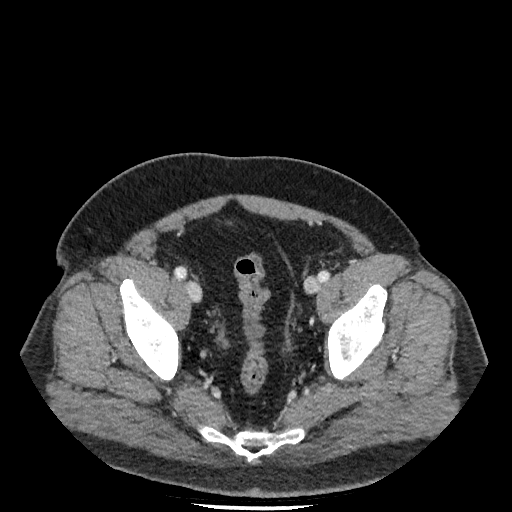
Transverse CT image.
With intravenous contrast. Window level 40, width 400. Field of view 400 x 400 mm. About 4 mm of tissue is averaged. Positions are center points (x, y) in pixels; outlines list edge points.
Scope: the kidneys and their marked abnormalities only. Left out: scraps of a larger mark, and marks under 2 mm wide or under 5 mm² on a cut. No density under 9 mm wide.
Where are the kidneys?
The slice lies below the level of the kidney, by about 12 cm; no kidney tissue is cut.
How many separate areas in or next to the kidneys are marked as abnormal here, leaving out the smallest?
None.